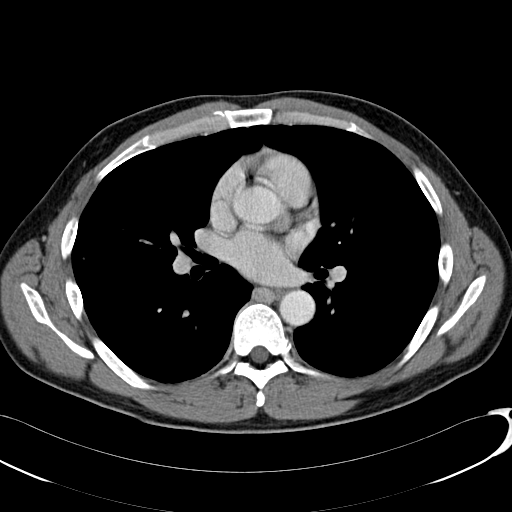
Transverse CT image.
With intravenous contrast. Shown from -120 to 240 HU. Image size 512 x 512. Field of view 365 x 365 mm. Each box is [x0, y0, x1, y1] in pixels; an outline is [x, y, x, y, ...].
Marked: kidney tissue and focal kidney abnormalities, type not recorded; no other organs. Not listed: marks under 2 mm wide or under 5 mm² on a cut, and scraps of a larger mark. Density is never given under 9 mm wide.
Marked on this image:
The slice lies above the level of the kidneys, by about 14 cm; no kidney tissue is cut.